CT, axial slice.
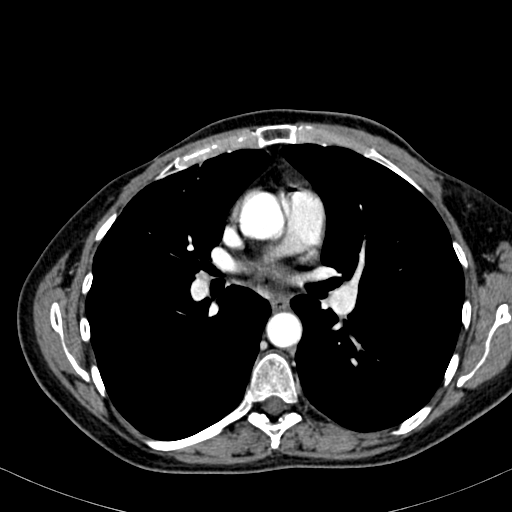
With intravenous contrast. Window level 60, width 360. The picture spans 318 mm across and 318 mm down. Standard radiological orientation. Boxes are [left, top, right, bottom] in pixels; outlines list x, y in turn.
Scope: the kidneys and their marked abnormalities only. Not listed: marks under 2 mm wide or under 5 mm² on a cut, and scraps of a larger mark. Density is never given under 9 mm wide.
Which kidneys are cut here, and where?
No kidney is on this slice, which lies about 13 cm above the level of the kidneys.
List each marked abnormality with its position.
None.